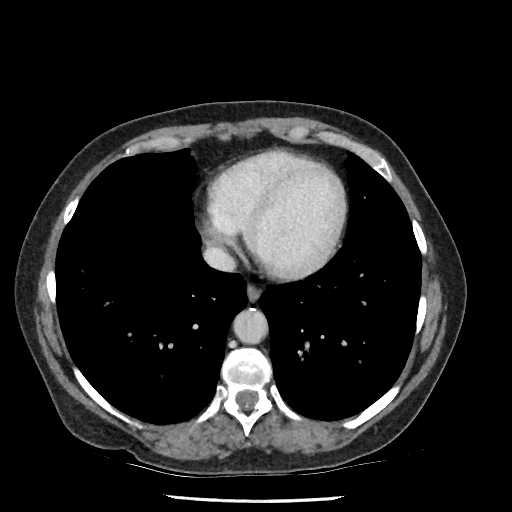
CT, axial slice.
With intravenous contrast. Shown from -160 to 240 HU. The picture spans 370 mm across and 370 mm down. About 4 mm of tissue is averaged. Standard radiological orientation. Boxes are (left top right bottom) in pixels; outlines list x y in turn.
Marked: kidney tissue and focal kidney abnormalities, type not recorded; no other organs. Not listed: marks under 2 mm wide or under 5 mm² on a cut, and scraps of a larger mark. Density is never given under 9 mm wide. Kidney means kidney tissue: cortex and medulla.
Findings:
This slice is about 8 cm above the level of the kidneys and shows no kidney.